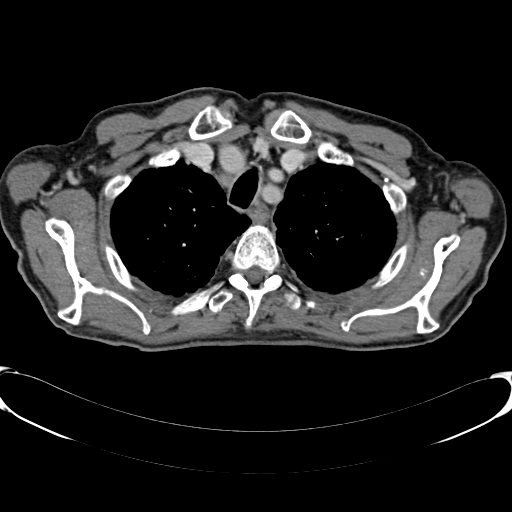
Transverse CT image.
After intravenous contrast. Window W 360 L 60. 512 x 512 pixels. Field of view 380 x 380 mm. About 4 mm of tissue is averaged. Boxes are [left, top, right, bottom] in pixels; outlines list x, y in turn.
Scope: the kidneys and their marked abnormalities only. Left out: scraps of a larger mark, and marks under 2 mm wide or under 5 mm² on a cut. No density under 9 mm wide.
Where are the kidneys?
This slice is roughly 23 cm above the level of the kidneys and shows no kidney.
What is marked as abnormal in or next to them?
None.